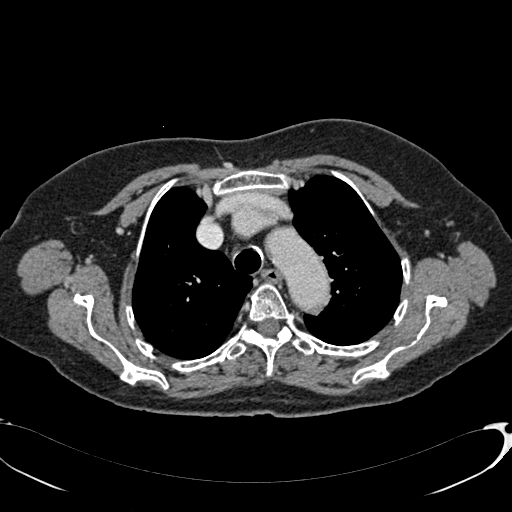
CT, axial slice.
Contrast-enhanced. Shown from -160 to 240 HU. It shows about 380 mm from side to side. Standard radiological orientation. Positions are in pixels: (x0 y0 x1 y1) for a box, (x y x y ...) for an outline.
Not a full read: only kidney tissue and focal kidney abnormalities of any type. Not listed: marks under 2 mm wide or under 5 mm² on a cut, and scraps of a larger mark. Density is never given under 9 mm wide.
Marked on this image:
The slice lies above the level of the kidneys, by about 21 cm; no kidney tissue is cut.